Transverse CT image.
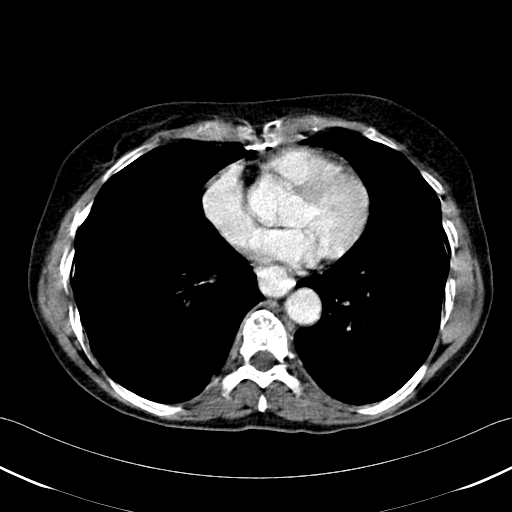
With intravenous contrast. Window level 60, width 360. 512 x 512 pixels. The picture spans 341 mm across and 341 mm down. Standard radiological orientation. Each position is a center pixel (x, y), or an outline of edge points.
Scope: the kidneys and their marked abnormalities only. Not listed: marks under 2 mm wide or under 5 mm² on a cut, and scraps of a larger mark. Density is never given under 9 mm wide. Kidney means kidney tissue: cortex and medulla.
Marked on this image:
No kidney is on this slice, which lies roughly 6 cm above the level of the kidneys.